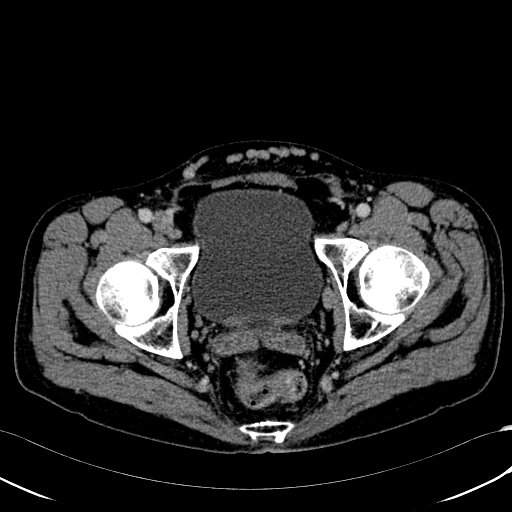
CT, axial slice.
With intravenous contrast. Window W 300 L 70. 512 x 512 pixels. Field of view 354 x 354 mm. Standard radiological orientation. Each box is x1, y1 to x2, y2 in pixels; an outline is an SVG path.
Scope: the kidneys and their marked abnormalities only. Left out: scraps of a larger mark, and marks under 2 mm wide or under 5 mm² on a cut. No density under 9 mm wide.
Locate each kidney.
This slice is roughly 16 cm below the level of the kidneys and shows no kidney.
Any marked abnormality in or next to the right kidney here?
No.
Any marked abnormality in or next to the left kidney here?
No.